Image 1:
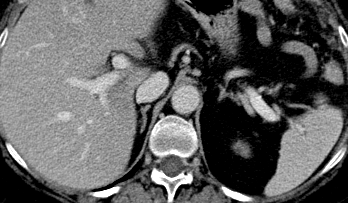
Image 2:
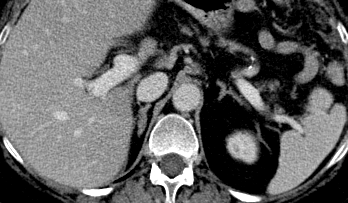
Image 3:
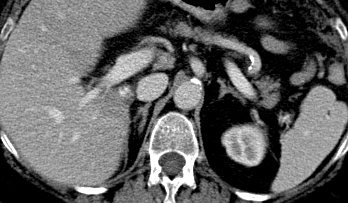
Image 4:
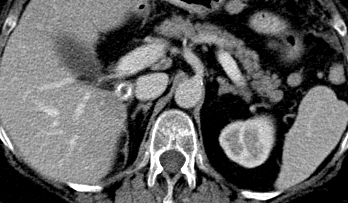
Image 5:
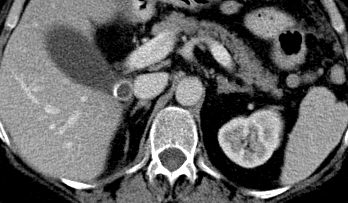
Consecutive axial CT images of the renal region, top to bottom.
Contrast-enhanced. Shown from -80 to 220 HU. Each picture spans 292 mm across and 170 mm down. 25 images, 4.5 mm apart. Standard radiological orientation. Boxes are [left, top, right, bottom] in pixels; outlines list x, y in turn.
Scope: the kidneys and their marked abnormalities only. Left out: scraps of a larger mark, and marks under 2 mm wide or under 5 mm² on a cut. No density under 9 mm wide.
Left kidney: first seen on image 1. On image 2, left kidney [225, 129, 260, 165]. Images 1 to 5: no focal abnormality recorded.
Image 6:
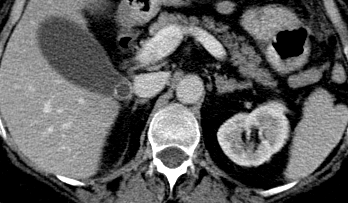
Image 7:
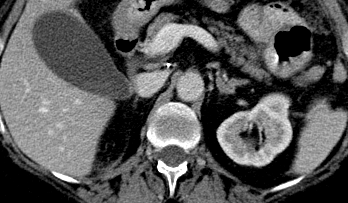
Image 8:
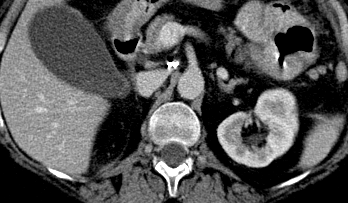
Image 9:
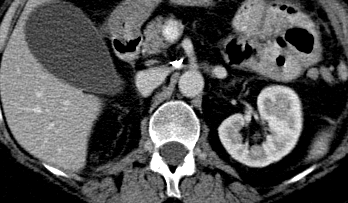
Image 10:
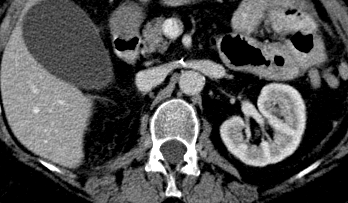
On image 8, left kidney [215, 87, 300, 169]. Marked area at the sinus of the left kidney, on image 9 at [250, 128, 263, 144]; as with every area marked in the sinus, lesion and collecting system are not told apart; drawn on only a few slices.
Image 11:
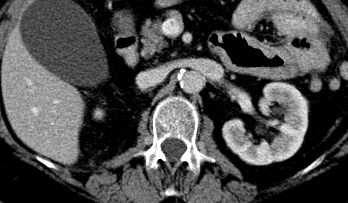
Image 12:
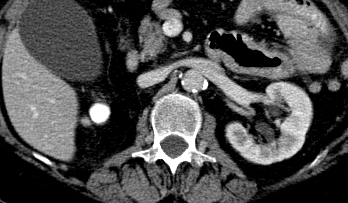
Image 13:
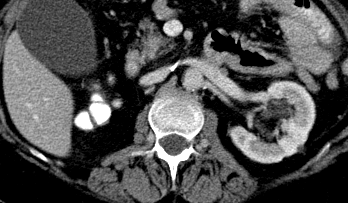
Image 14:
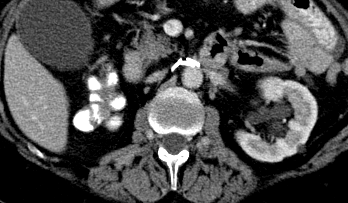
Image 11: left kidney outline [272, 82, 284, 82, 285, 84, 294, 86, 307, 99, 308, 128, 306, 134, 304, 135, 301, 147, 289, 159, 273, 162, 269, 165, 253, 165, 252, 163, 242, 160, 228, 147, 226, 141, 224, 140, 222, 129, 224, 123, 228, 120, 240, 119, 244, 123, 244, 127, 246, 129, 248, 137, 257, 146, 261, 142, 264, 141, 270, 143, 274, 140, 279, 134, 278, 126, 284, 121, 285, 108, 280, 104, 274, 103, 270, 107, 270, 112, 268, 114, 263, 114, 260, 109, 260, 100, 264, 97, 264, 88, 266, 85, 271, 84]. Marked area at the sinus of the left kidney, on images 11 to 12, widest on image 12 at [266, 106, 283, 118]. The left kidney has a focal abnormality of 10 mm, posterolateral mid portion, on images 13 to 14, widest on image 13 at [295, 142, 307, 155]. Another marked area on the left continues beyond image 14.
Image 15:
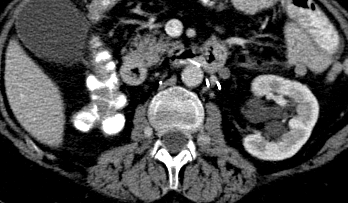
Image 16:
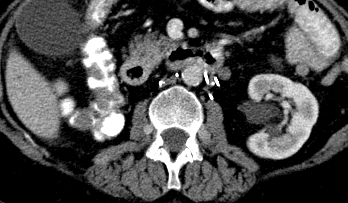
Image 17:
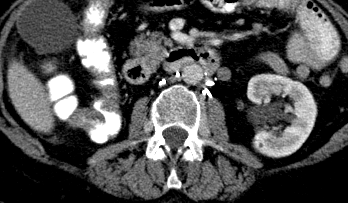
On image 15, left kidney outline [260, 75, 277, 75, 285, 79, 300, 82, 301, 84, 307, 86, 318, 100, 319, 117, 316, 121, 312, 132, 310, 133, 307, 142, 296, 154, 288, 157, 287, 159, 259, 159, 258, 157, 248, 153, 245, 148, 244, 138, 247, 135, 255, 134, 256, 132, 260, 132, 270, 142, 275, 142, 278, 140, 289, 131, 290, 119, 295, 116, 297, 112, 296, 106, 293, 100, 287, 97, 286, 95, 270, 93, 259, 98, 254, 97, 251, 91, 251, 85, 253, 80]. Focal abnormality of the left kidney, seen on image 17, [258, 141, 264, 149]; under 5 mm on this cut. Another marked area on the left continues beyond image 17.
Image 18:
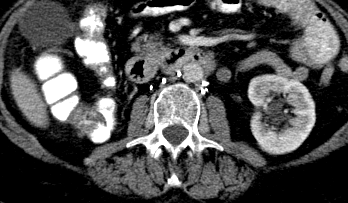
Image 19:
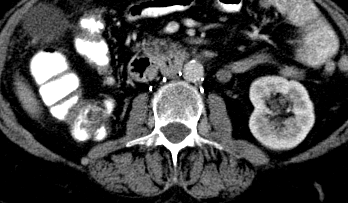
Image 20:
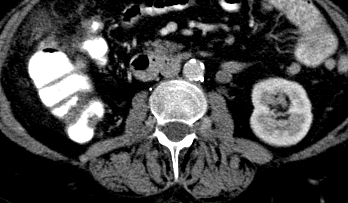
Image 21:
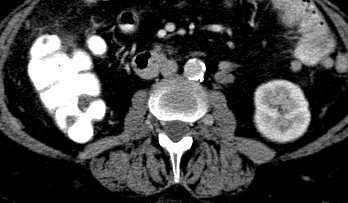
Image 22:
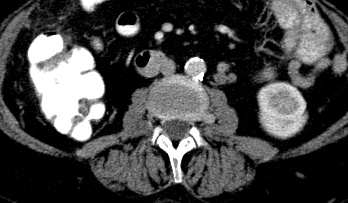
On image 18, left kidney outline [266, 74, 281, 75, 284, 78, 300, 81, 303, 85, 307, 87, 314, 100, 316, 116, 313, 129, 301, 146, 294, 150, 293, 152, 285, 154, 267, 153, 259, 147, 256, 139, 252, 134, 251, 120, 252, 116, 258, 111, 261, 115, 261, 121, 268, 126, 273, 126, 278, 132, 286, 128, 290, 124, 290, 120, 295, 116, 294, 107, 288, 103, 287, 96, 281, 93, 272, 94, 267, 99, 267, 101, 263, 103, 264, 105, 267, 105, 266, 107, 260, 107, 259, 109, 251, 103, 250, 99, 248, 98, 248, 86, 250, 85, 251, 80, 256, 76]. Area marked in the left renal sinus, seen from image 11 to 19; on image 15 it is at outline [247, 101, 254, 102, 257, 105, 259, 104, 266, 104, 273, 106, 277, 105, 280, 109, 288, 109, 287, 116, 279, 121, 282, 125, 280, 135, 269, 139, 266, 137, 266, 131, 268, 129, 261, 119, 257, 123, 248, 120, 245, 115]; attenuation near 5 HU, hypodense to the adjacent parenchyma (95 HU).
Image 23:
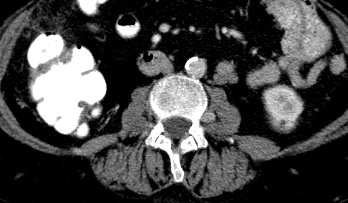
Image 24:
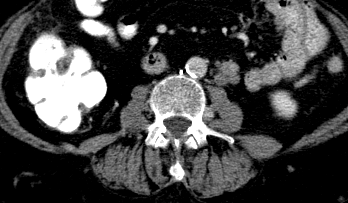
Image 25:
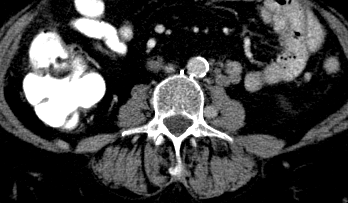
The left kidney ends on image 24.
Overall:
The right renal fossa holds no kidney.
Left kidney: about 12.5 cm long, about 200 mL of kidney tissue, five marked areas seen on these images.